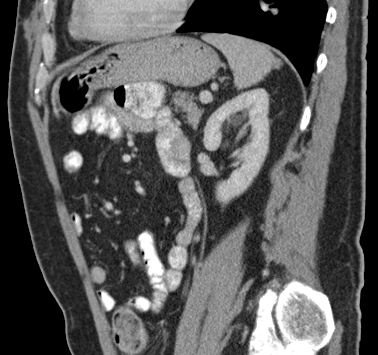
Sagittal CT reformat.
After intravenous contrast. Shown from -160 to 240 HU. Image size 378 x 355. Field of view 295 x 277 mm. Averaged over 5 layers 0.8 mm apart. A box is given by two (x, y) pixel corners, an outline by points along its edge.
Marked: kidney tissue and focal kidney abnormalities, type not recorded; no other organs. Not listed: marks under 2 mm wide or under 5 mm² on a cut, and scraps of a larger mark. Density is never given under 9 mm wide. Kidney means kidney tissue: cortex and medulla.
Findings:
Left kidney (202, 86)-(271, 206).
No focal abnormality is marked in the left kidney on this image.